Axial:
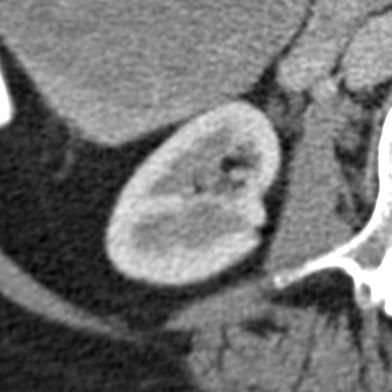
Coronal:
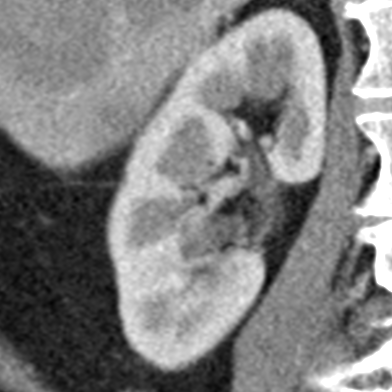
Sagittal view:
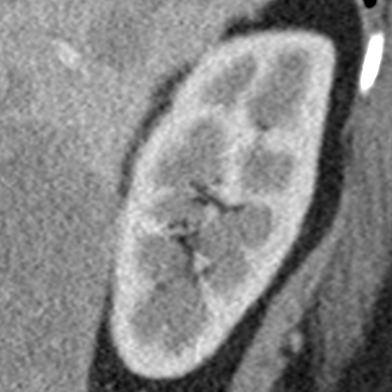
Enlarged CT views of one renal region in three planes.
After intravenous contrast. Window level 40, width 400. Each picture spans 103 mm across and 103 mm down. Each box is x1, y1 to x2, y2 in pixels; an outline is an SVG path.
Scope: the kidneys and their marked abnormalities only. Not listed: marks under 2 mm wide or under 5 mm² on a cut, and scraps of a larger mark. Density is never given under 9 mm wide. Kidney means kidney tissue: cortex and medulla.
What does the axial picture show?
Right kidney tissue: outline M231 101H244L265 116L275 132L280 148L277 172L259 195V200L266 210V217L261 226V235L258 233L255 236L251 250L244 257L200 280L191 283H177L175 281H148L136 278L113 261L107 248L112 220L120 205V195L126 182L132 173L145 165L171 137L197 119L203 118L218 106L226 105Z.
No focal abnormality is marked in the right kidney on this image.
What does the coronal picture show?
Right kidney tissue: outline M275 11L287 12L299 17L318 42L319 55L324 64L326 78V148L322 163L314 176L305 181L288 183L275 178L274 130L278 109L285 101L283 97L245 98L226 114V123L232 135L230 149L212 163L206 180L189 187L186 191L203 214L207 227L218 244L230 250L245 247L256 251L264 264L265 274L255 299L245 316L212 347L180 368H163L131 346L121 321L118 301L120 270L109 242L110 212L128 169L133 147L170 94L181 72L203 51L251 17Z.
No abnormality is recorded in the right kidney on this cut.
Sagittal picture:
Right kidney tissue: outline M260 30L308 31L330 40L334 46V73L330 87L329 113L316 161L311 198L296 237L265 292L226 337L199 365L178 378L150 379L141 377L129 367L111 318L112 293L118 278L121 253L122 209L131 174L157 120L165 109L167 98L180 87L192 70L221 44Z.
No focal abnormality is marked in the right kidney on this image.